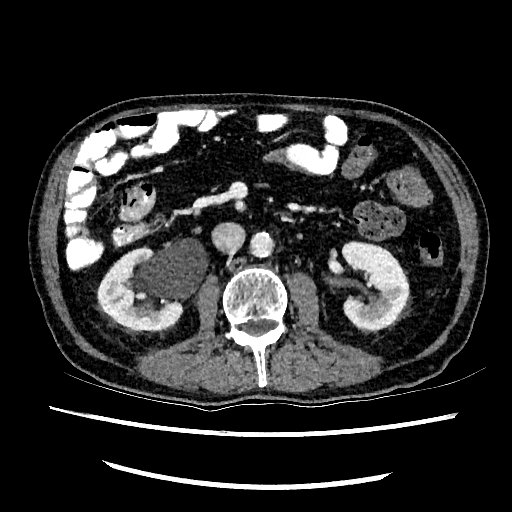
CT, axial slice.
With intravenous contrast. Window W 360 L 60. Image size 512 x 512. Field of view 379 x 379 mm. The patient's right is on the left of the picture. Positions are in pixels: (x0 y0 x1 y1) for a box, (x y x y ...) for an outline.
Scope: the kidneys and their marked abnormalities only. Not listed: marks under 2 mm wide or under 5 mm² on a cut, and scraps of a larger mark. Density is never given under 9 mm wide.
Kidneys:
Right kidney tissue: outline (143 247 151 250 153 255 147 261 137 265 132 270 131 276 123 283 123 284 134 293 134 300 132 301 132 304 137 308 146 309 147 311 157 311 158 309 164 307 166 304 178 303 181 305 182 312 177 322 173 326 166 328 162 331 132 331 130 328 116 323 110 316 103 311 98 298 98 290 100 284 103 281 104 277 107 275 109 270 111 269 111 267 124 255 130 253 135 249 140 249); the slice crosses its interpolar region. Left kidney tissue: outline (349 242 375 244 375 246 382 247 383 249 389 251 397 259 401 268 403 269 405 276 407 277 409 288 407 304 405 305 403 311 401 312 399 317 394 321 393 324 391 324 388 327 382 328 381 330 362 330 361 328 355 326 351 322 349 317 344 313 344 301 349 299 357 299 361 300 363 303 367 305 369 305 372 304 380 294 372 285 369 285 370 274 365 270 355 269 354 267 349 265 344 259 342 249 343 246), cut through its interpolar region.
No focal abnormality is marked in either kidney on this image.